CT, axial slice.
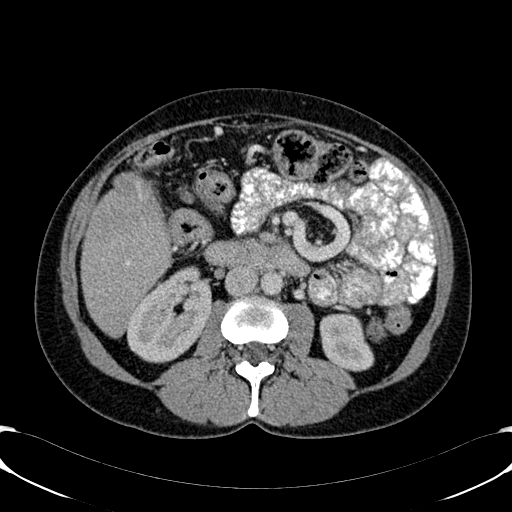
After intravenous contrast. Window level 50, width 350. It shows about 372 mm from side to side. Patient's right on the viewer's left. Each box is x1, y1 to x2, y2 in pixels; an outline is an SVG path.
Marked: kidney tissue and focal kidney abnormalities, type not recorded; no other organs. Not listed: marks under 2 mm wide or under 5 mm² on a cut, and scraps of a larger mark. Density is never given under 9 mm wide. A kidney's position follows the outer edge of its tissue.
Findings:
Right kidney tissue: x1=125 y1=263 x2=214 y2=366, cut through its interpolar region. Left kidney x1=318 y1=312 x2=376 y2=372, cut through its lower pole.
No focal abnormality is marked in either kidney on this image.